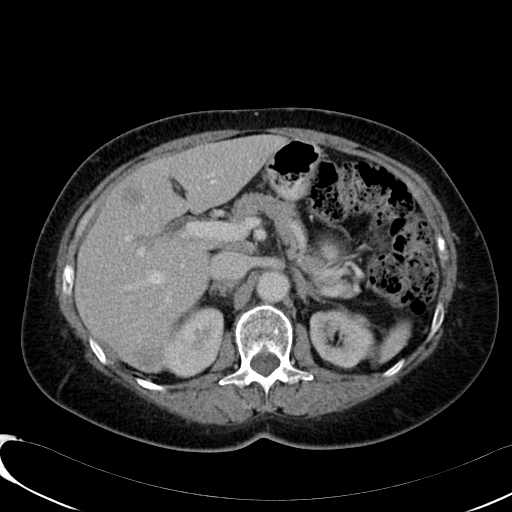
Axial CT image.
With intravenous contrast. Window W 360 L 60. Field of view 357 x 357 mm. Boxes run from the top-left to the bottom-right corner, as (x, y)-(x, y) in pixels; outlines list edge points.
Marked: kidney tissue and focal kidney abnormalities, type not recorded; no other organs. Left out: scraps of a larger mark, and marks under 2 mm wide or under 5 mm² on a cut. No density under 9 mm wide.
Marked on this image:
Right kidney (161, 306)-(226, 379); the slice crosses its upper pole. Left kidney tissue: (308, 308)-(375, 370), cut through its upper pole.
No focal abnormality is marked in either kidney on this image.